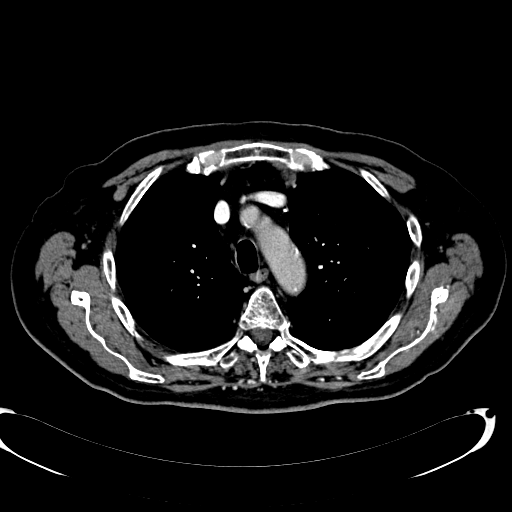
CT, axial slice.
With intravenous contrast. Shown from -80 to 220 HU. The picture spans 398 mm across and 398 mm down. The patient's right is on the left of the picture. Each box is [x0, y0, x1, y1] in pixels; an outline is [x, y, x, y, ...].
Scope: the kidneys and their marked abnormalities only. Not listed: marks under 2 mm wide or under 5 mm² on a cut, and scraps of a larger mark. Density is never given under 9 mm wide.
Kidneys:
The slice lies above the level of the kidneys, by about 20 cm; no kidney tissue is cut.